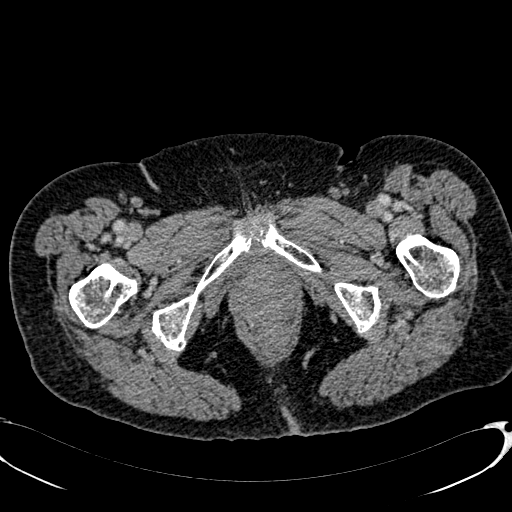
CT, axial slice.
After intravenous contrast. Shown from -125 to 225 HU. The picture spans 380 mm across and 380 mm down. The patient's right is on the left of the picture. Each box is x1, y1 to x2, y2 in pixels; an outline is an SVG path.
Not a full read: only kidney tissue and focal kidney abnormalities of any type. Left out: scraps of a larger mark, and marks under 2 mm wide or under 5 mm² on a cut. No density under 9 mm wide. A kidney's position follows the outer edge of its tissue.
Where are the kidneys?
No kidney is on this slice, which lies roughly 17 cm below the level of the kidneys.
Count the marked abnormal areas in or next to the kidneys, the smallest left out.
None.